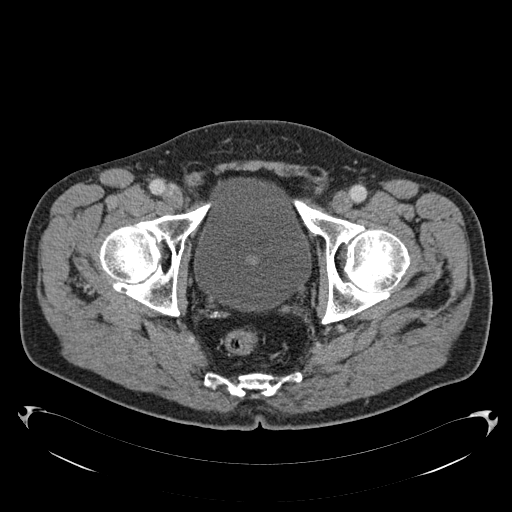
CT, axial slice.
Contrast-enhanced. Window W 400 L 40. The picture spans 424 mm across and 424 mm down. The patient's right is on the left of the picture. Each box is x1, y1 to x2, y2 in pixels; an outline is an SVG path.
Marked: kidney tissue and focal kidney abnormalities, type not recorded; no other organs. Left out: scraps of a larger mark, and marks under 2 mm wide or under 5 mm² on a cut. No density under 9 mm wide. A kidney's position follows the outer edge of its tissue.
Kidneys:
This slice is roughly 17 cm below the level of the kidney and shows no kidney.